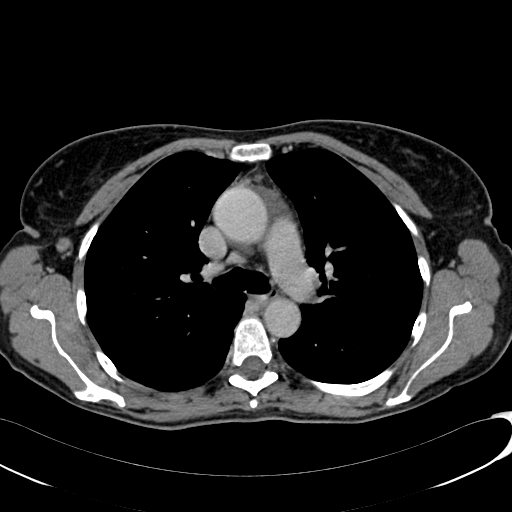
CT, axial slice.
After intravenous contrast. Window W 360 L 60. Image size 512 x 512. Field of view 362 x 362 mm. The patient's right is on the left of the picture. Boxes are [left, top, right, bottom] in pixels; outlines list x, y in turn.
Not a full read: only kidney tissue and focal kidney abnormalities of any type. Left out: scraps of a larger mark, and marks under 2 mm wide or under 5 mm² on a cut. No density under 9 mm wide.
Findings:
The slice lies above the level of the kidneys, by roughly 14 cm; no kidney tissue is cut.